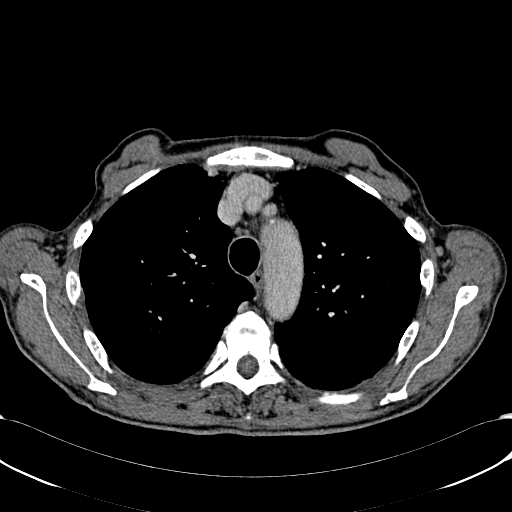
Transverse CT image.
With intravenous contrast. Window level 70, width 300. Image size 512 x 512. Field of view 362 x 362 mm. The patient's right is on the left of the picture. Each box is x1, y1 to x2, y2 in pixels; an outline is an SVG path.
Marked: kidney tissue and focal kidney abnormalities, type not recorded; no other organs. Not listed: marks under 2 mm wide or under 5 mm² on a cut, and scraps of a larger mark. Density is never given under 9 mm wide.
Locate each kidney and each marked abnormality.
This slice is roughly 21 cm above the level of the kidneys and shows no kidney.